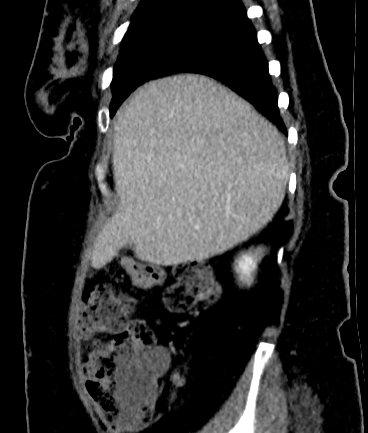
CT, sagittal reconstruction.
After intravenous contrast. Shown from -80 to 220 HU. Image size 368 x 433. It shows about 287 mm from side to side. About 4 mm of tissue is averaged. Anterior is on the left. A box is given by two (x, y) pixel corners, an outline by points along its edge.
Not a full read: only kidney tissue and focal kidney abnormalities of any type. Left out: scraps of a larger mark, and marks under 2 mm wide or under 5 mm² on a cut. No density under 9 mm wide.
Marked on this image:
Right kidney (233, 247)-(266, 287).
The right kidney shows no marked lesion here.